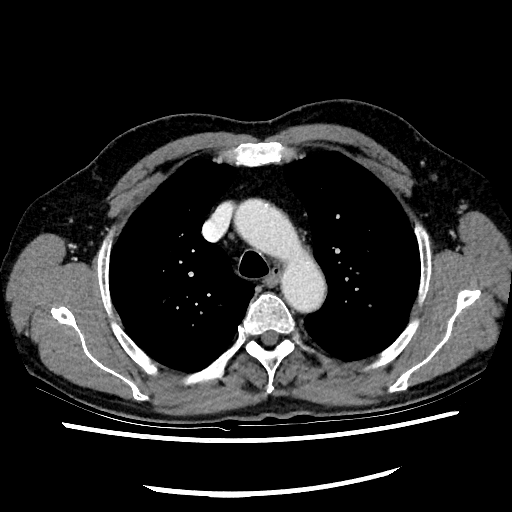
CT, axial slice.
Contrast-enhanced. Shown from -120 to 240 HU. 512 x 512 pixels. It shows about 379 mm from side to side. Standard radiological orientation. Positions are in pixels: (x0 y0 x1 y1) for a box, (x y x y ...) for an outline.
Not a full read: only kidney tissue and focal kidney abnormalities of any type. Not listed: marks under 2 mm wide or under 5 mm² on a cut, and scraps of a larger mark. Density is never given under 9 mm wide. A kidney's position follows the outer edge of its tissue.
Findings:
This slice is about 21 cm above the level of the kidneys and shows no kidney.